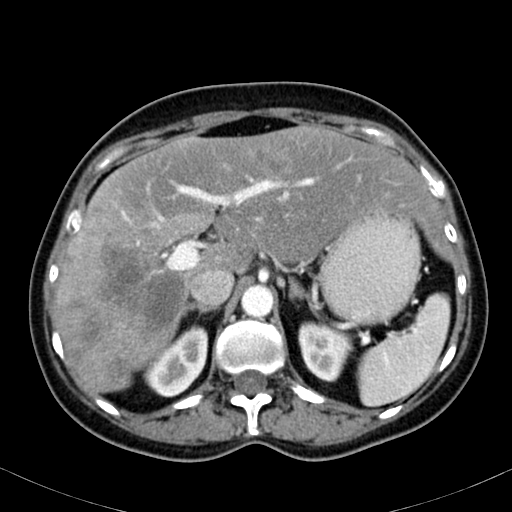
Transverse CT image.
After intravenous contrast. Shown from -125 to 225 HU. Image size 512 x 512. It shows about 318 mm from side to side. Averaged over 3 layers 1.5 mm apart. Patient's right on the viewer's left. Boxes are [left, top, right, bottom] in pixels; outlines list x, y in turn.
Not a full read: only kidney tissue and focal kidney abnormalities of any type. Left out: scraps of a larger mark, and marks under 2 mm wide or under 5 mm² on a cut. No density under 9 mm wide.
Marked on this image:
Right kidney tissue: outline [194, 329, 203, 329, 206, 331, 208, 338, 207, 360, 200, 374, 185, 390, 174, 397, 164, 397, 150, 387, 146, 381, 146, 373, 156, 360, 176, 343, 185, 333]; the slice crosses its upper pole. Left kidney tissue: outline [305, 324, 318, 325, 339, 333, 345, 338, 347, 343, 346, 355, 340, 375, 335, 380, 327, 381, 320, 378, 313, 373, 307, 366, 300, 345, 300, 328, 302, 325], at the level of its upper pole.
No focal abnormality is marked in either kidney on this image.